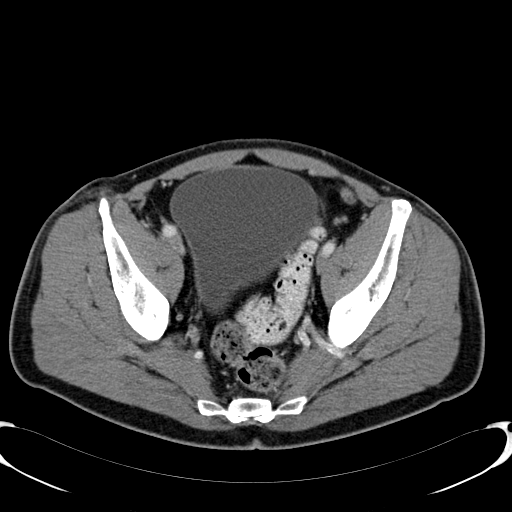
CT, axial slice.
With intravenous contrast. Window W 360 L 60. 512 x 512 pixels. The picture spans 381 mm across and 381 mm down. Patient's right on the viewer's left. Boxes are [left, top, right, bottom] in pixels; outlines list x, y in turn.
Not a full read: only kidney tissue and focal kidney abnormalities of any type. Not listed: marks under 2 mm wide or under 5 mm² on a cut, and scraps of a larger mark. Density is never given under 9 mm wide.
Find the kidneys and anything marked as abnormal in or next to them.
No kidney is on this slice, which lies about 15 cm below the level of the kidneys.